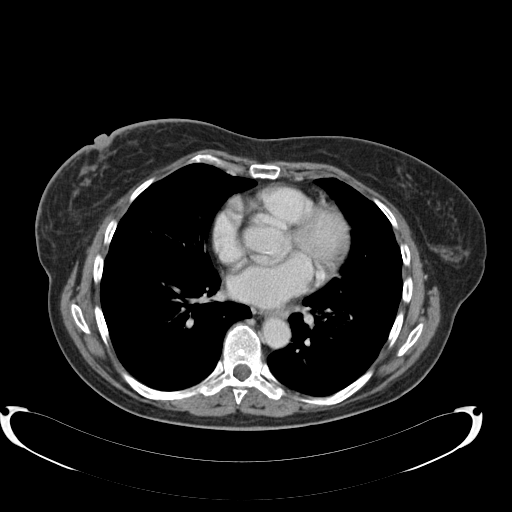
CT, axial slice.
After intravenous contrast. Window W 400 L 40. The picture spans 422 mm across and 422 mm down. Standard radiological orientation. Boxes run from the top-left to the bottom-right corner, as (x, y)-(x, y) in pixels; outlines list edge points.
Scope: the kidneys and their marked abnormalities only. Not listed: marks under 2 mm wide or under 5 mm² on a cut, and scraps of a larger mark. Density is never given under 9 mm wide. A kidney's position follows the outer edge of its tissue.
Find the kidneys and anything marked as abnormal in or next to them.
No kidney is on this slice, which lies roughly 9 cm above the level of the kidneys.